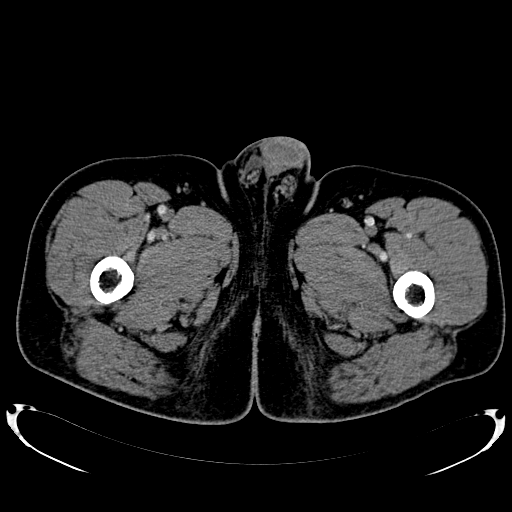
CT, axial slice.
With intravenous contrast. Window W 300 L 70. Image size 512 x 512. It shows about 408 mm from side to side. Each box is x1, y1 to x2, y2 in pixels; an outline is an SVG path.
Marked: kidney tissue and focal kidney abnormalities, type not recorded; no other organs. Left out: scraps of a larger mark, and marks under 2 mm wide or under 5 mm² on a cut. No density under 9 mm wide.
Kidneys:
No kidney is on this slice, which lies roughly 23 cm below the level of the kidneys.